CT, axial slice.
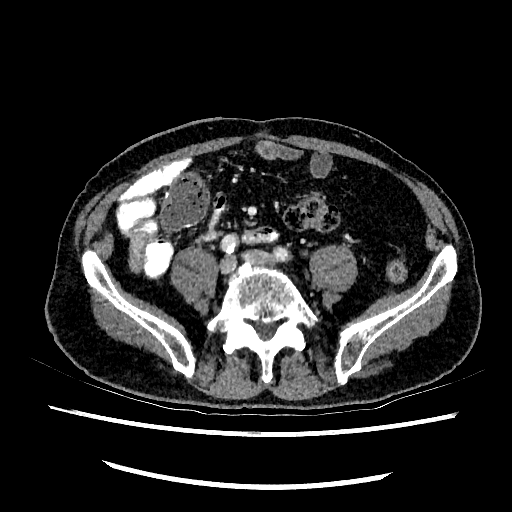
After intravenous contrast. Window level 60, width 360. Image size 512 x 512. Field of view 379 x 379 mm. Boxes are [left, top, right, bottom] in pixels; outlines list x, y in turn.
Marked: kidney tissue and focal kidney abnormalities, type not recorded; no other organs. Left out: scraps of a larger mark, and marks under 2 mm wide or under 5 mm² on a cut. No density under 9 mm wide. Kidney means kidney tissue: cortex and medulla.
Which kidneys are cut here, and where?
The slice lies below the level of the kidneys, by about 6 cm; no kidney tissue is cut.
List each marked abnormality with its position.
None.